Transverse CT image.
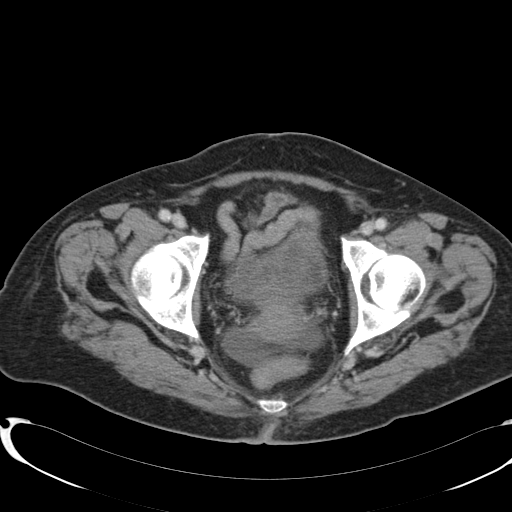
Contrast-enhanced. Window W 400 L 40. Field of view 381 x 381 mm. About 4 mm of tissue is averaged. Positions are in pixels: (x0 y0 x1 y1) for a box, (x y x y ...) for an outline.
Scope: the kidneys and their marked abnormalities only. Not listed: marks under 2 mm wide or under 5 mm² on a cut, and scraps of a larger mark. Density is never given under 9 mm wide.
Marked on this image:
This slice is about 14 cm below the level of the kidneys and shows no kidney.